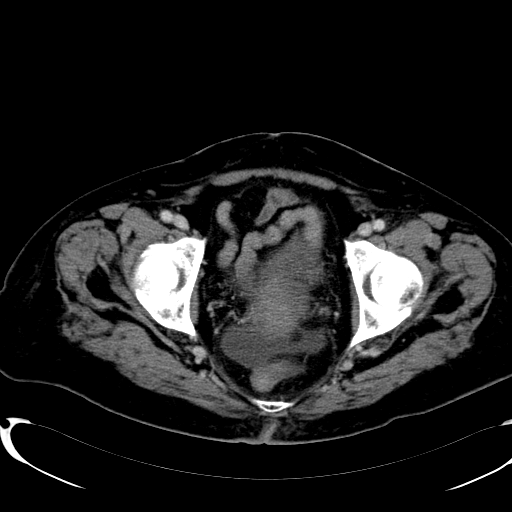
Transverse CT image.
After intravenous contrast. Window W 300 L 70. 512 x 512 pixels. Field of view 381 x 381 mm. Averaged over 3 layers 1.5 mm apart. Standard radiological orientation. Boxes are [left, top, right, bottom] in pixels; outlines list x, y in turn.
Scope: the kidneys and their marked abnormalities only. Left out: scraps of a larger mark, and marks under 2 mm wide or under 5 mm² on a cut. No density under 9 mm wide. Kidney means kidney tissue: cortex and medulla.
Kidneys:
The slice lies below the level of the kidneys, by roughly 14 cm; no kidney tissue is cut.